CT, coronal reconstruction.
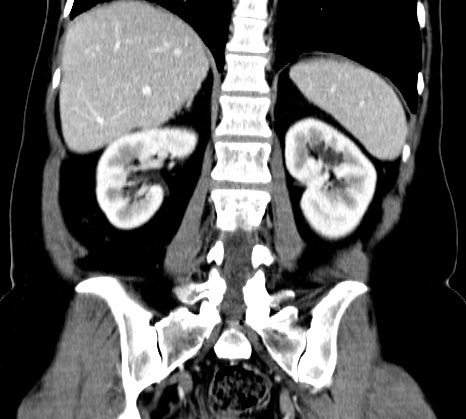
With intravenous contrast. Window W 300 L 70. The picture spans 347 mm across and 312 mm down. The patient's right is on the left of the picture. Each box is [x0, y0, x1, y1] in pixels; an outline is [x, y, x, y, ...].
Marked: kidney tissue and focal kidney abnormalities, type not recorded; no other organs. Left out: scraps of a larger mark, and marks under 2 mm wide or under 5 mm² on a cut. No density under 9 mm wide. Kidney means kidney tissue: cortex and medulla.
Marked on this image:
Right kidney [94, 126, 198, 232]. The left renal parenchyma is at [283, 116, 378, 240].
No focal abnormality is marked in either kidney on this image.